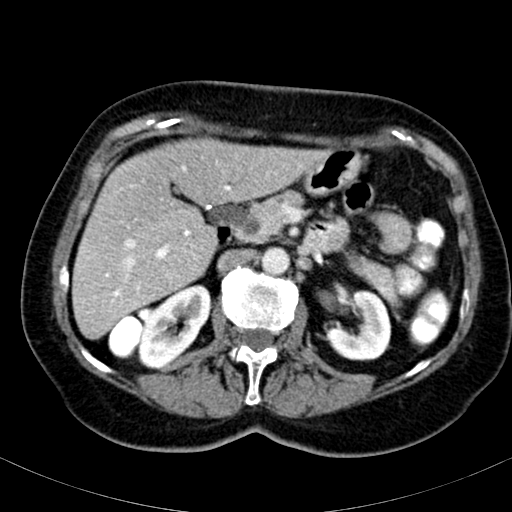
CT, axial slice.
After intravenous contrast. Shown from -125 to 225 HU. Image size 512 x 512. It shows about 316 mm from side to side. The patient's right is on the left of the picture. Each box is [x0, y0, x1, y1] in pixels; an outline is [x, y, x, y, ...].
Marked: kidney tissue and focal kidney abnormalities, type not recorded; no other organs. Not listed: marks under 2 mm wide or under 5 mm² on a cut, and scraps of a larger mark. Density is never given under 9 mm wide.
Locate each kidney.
Right kidney [137, 283, 213, 370], at the level of its lower third. Left kidney [325, 290, 393, 362], at the level of its middle third.
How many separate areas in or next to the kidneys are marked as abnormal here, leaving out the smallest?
None.
No focal abnormality is marked in either kidney on this image.